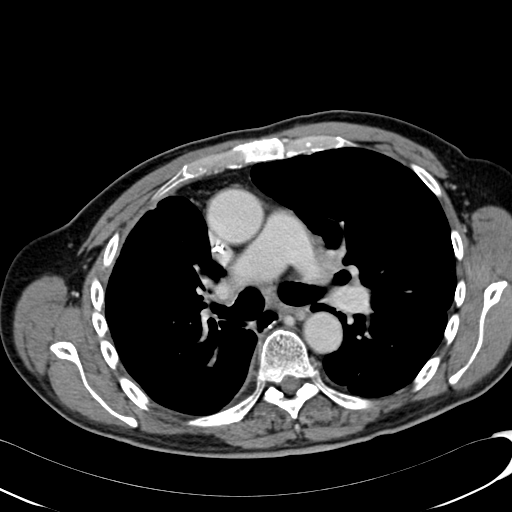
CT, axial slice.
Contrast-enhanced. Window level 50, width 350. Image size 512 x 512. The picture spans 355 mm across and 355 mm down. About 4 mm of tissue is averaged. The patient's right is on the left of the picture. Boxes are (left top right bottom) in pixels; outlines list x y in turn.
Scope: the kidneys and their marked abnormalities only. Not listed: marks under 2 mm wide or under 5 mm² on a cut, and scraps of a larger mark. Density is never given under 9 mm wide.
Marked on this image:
No kidney is on this slice, which lies about 15 cm above the level of the kidneys.